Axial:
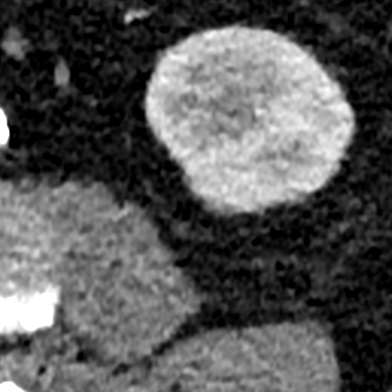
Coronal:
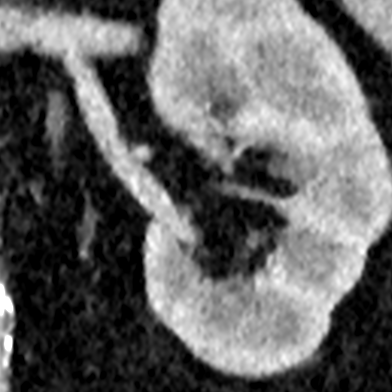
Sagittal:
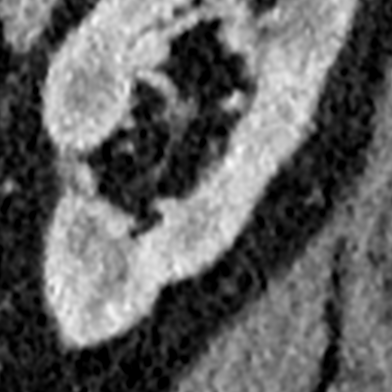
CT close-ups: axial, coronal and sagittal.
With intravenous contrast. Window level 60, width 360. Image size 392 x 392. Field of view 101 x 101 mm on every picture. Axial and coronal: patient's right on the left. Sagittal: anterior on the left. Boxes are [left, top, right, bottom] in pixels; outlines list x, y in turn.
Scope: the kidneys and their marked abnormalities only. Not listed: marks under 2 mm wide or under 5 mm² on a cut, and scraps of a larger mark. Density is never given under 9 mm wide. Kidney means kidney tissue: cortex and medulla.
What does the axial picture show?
Left kidney tissue: outline [227, 27, 251, 27, 263, 33, 280, 33, 282, 34, 278, 38, 287, 39, 297, 46, 293, 50, 295, 51, 313, 61, 330, 77, 336, 87, 350, 127, 343, 145, 328, 169, 309, 188, 297, 194, 238, 209, 207, 197, 191, 182, 181, 159, 162, 136, 161, 130, 160, 128, 157, 132, 152, 129, 151, 119, 146, 111, 148, 93, 158, 67, 162, 66, 183, 45, 192, 42, 198, 36], at the level of its lower pole.
No focal abnormality is recorded in the left kidney on this cut.
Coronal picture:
Left kidney tissue: outline [165, 0, 294, 0, 298, 7, 331, 38, 345, 56, 352, 72, 353, 85, 365, 110, 366, 121, 386, 158, 391, 184, 391, 204, 385, 222, 365, 250, 358, 275, 344, 290, 327, 325, 308, 353, 301, 360, 269, 375, 253, 376, 222, 368, 198, 354, 165, 320, 161, 311, 156, 307, 146, 283, 146, 246, 151, 233, 158, 228, 167, 230, 177, 240, 206, 276, 258, 275, 278, 246, 279, 233, 285, 223, 274, 203, 277, 199, 287, 197, 294, 191, 292, 183, 275, 172, 276, 158, 266, 150, 249, 146, 227, 131, 189, 131, 177, 128, 170, 123, 151, 84, 152, 71, 164, 39, 161, 20].
The left kidney shows no marked focal abnormality here.
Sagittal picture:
Left kidney tissue: in two parts, outline [100, 0, 186, 0, 175, 6, 136, 36, 128, 56, 130, 71, 127, 77, 130, 86, 122, 122, 116, 127, 104, 131, 91, 142, 95, 152, 79, 158, 65, 158, 57, 153, 64, 143, 57, 136, 51, 117, 45, 113, 45, 94, 58, 60, 79, 26, 96, 9] and outline [215, 0, 232, 0, 233, 5, 256, 15, 273, 10, 280, 0, 353, 0, 353, 3, 352, 15, 321, 80, 308, 127, 295, 147, 267, 177, 242, 225, 228, 244, 195, 271, 157, 285, 132, 320, 113, 335, 97, 341, 78, 341, 72, 338, 58, 321, 50, 282, 45, 272, 48, 242, 62, 202, 70, 197, 84, 197, 103, 203, 106, 208, 107, 232, 114, 242, 127, 232, 141, 233, 155, 229, 167, 220, 168, 206, 187, 204, 197, 196, 231, 152, 236, 135, 247, 115, 255, 93, 257, 71, 247, 59, 245, 52, 224, 37, 227, 18, 218, 11] (cut off by the picture's edge).
No focal abnormality is marked in the left kidney on this image.